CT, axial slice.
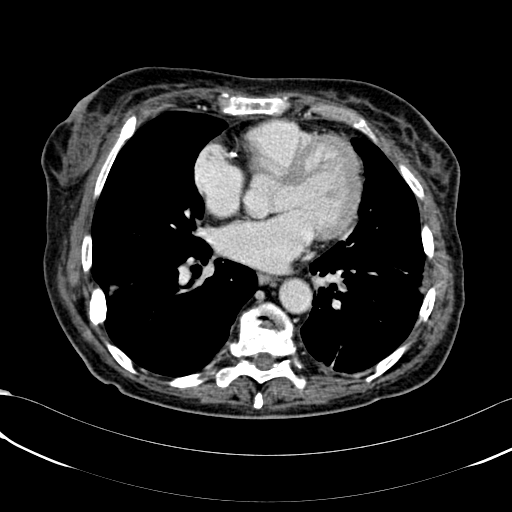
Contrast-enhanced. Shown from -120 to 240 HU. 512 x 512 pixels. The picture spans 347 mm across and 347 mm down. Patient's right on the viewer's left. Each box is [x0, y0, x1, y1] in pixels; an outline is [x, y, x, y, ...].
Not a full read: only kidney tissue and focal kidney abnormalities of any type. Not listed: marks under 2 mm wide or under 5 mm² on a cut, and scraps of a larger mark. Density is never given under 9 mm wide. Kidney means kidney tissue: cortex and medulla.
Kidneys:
The slice lies above the level of the kidneys, by roughly 8 cm; no kidney tissue is cut.